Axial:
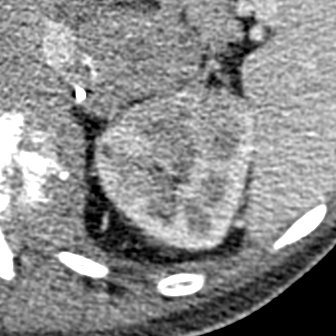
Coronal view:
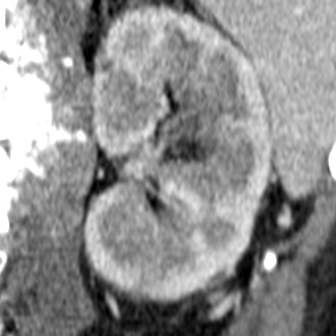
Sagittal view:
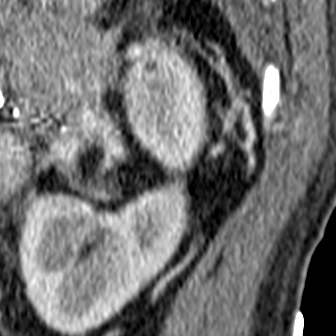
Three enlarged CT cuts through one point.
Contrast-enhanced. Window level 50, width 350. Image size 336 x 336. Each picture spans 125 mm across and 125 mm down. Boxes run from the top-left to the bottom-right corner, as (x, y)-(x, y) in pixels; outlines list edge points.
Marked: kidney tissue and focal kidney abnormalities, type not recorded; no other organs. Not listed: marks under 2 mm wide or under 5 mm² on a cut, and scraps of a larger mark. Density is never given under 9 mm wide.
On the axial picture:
The left renal parenchyma is at (94, 89)-(254, 253); the slice crosses its upper third.
Left renal lesion, at (101, 144)-(113, 159); under 5 mm on this cut.
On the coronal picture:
The left renal parenchyma is at (83, 8)-(274, 302).
Lesion of the left kidney, at (100, 60)-(112, 72); smaller than 5 mm in this plane.
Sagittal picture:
Left kidney tissue: in two parts, outline (167, 183) (174, 183) (177, 185) (177, 196) (185, 205) (185, 212) (181, 221) (181, 242) (176, 246) (175, 250) (167, 260) (148, 276) (142, 282) (140, 287) (115, 309) (106, 320) (88, 331) (80, 335) (69, 335) (47, 324) (42, 314) (34, 305) (32, 295) (27, 290) (29, 286) (23, 276) (23, 236) (30, 212) (34, 206) (32, 201) (35, 199) (40, 199) (46, 195) (55, 195) (61, 199) (69, 199) (75, 203) (84, 203) (97, 211) (123, 211) (129, 204) (136, 203) (144, 194) (156, 188) (161, 188) and outline (153, 45) (163, 46) (177, 55) (181, 59) (184, 68) (189, 72) (198, 87) (194, 96) (199, 100) (201, 107) (200, 142) (193, 158) (188, 163) (174, 171) (164, 166) (149, 151) (139, 138) (136, 130) (137, 125) (132, 118) (133, 108) (130, 103) (130, 85) (134, 76) (134, 60) (149, 46).
- Lesion of the left kidney, at (144, 60)-(157, 72); smaller than 5 mm in this plane.
The lesion at (101, 144)-(113, 159) (axial), (100, 60)-(112, 72) (coronal) and (144, 60)-(157, 72) (sagittal) is one and the same: left kidney, medial upper third, under 5 mm on the axial cut.